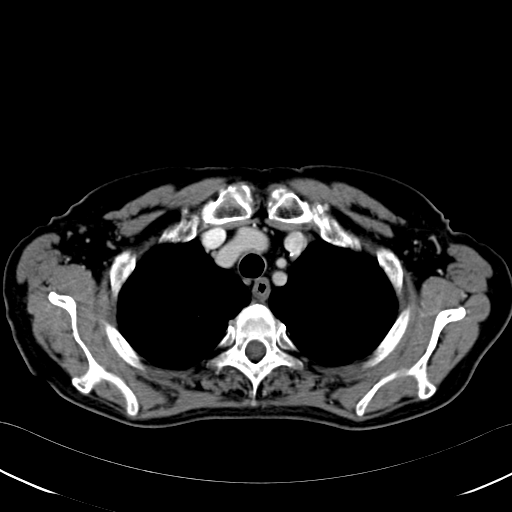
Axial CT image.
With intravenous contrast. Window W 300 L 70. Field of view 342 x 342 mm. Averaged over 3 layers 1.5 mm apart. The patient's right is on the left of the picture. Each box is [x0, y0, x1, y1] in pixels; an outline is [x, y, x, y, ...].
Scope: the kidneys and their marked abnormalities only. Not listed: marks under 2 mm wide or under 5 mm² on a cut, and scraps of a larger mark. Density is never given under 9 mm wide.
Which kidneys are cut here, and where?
No kidney is on this slice, which lies about 23 cm above the level of the kidneys.
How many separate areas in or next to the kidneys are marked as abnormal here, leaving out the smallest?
None.